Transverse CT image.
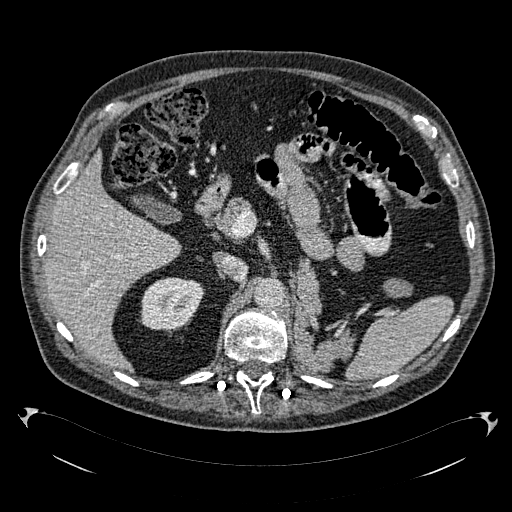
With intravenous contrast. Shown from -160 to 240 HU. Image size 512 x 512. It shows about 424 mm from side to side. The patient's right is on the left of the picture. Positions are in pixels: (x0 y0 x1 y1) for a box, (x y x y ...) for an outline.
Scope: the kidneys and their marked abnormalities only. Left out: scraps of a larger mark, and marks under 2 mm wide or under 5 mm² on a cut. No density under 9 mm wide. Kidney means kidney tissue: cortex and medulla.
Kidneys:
The right renal parenchyma is at (140 277 204 331), cut through its upper pole. The left kidney is not seen on this cut.
No focal abnormality is marked in the right kidney on this image.